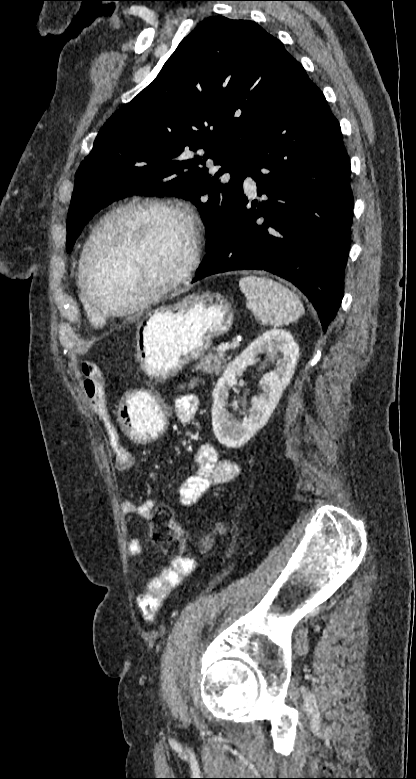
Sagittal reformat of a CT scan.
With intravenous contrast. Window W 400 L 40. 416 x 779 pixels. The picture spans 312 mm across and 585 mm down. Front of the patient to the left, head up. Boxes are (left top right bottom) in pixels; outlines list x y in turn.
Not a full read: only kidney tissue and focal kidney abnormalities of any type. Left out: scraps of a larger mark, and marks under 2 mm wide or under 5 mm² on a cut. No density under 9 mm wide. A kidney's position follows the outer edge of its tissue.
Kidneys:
Left kidney tissue: outline (271 329 285 329 290 331 292 333 294 340 299 345 299 358 294 375 284 390 269 420 257 434 243 446 226 446 218 441 214 435 211 413 213 406 213 389 232 360 256 338).
No focal lesion is recorded in the left kidney on this cut.